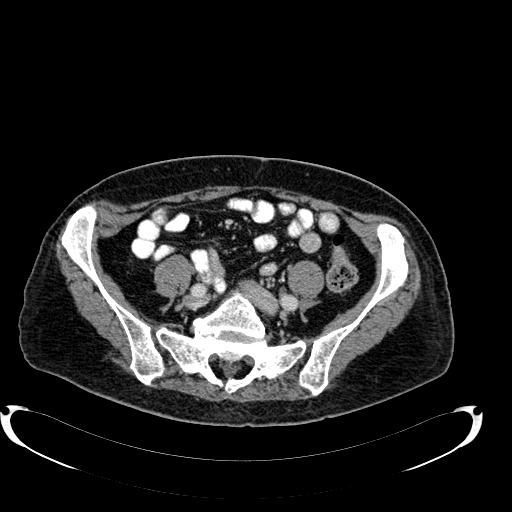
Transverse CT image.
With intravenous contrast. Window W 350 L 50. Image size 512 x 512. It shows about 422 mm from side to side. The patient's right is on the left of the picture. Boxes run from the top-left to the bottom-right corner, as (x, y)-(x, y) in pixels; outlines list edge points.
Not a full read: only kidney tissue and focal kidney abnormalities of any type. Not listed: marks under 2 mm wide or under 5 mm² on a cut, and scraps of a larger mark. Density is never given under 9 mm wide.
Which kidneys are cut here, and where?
No kidney is on this slice, which lies about 7 cm below the level of the kidneys.
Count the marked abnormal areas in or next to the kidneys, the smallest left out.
None.